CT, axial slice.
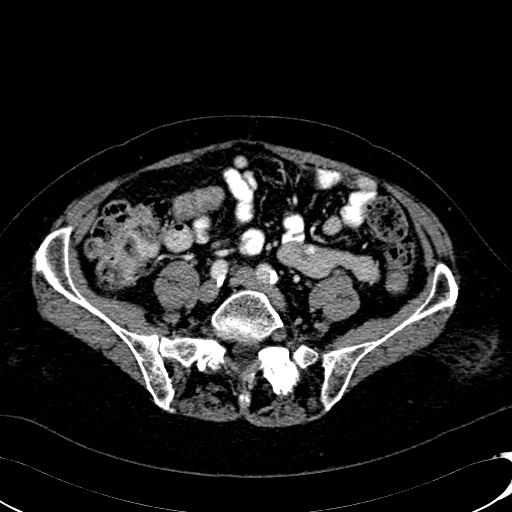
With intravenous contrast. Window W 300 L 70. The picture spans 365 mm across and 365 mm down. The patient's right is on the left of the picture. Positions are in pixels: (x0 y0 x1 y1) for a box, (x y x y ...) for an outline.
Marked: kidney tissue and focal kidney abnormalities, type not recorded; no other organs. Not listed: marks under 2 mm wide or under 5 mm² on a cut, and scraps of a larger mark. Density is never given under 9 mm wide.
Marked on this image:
The slice lies below the level of the kidneys, by roughly 3 cm; no kidney tissue is cut.